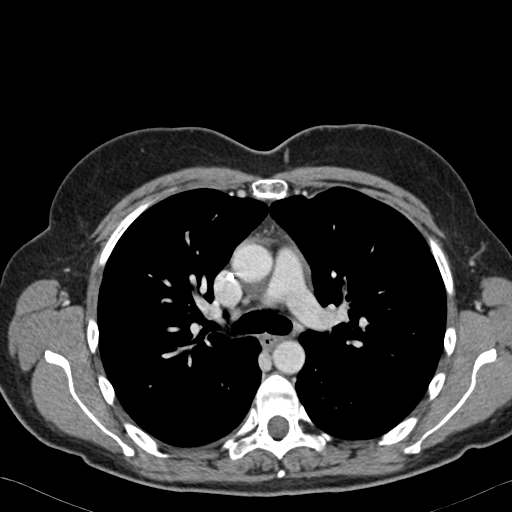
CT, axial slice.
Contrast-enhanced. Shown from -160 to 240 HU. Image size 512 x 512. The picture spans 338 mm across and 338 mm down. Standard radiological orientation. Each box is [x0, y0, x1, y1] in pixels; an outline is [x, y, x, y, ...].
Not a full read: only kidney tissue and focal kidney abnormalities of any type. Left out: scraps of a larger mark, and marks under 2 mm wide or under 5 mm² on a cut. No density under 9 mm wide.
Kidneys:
No kidney is on this slice, which lies roughly 14 cm above the level of the kidneys.